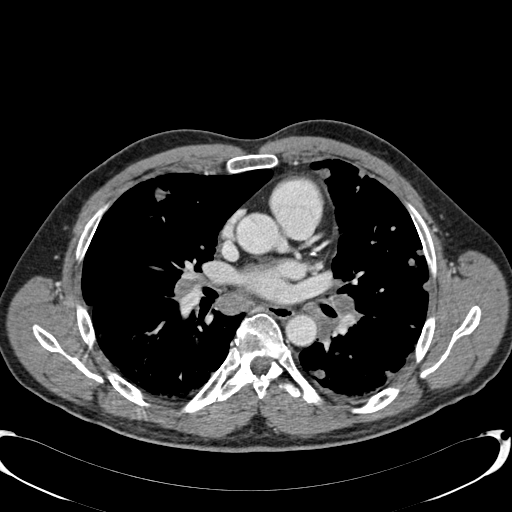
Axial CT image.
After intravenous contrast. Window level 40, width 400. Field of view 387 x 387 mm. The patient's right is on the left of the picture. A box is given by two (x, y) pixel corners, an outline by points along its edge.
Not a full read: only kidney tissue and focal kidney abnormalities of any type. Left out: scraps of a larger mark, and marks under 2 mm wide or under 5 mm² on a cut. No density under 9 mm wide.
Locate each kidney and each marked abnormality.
No kidney is on this slice, which lies roughly 12 cm above the level of the kidney.